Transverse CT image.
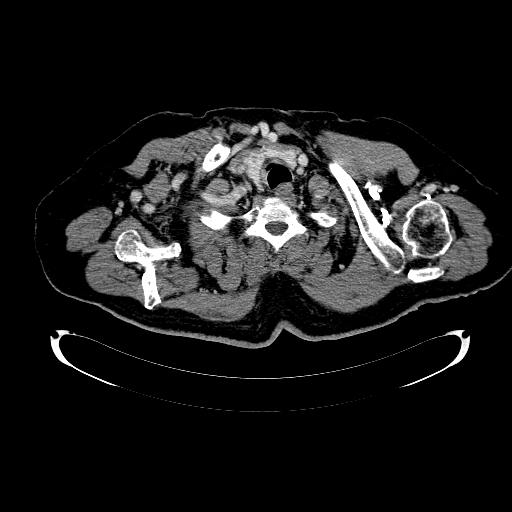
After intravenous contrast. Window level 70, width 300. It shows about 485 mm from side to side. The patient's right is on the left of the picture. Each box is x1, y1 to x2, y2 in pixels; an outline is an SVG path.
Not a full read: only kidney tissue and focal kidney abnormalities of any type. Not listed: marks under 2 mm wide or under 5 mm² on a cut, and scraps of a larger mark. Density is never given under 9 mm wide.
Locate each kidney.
The slice lies above the level of the kidneys, by about 27 cm; no kidney tissue is cut.
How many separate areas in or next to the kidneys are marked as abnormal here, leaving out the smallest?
None.